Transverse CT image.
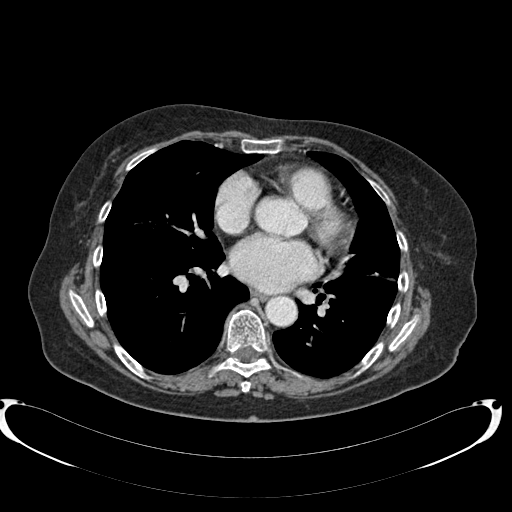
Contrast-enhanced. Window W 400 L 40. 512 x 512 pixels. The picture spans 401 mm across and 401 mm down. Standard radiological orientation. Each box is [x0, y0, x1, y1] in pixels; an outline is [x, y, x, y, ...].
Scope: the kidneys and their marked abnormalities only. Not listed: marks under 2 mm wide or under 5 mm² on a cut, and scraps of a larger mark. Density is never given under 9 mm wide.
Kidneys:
The slice lies above the level of the kidneys, by roughly 10 cm; no kidney tissue is cut.